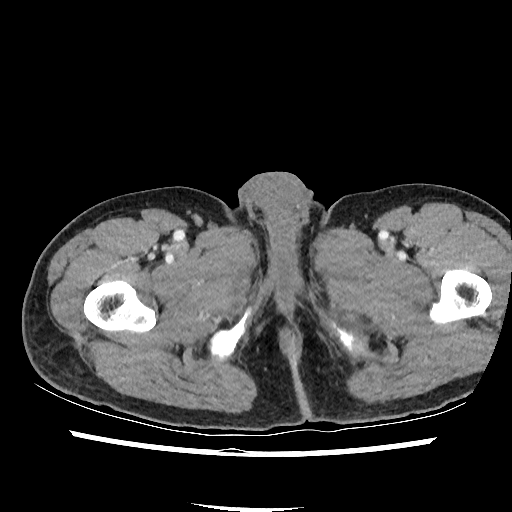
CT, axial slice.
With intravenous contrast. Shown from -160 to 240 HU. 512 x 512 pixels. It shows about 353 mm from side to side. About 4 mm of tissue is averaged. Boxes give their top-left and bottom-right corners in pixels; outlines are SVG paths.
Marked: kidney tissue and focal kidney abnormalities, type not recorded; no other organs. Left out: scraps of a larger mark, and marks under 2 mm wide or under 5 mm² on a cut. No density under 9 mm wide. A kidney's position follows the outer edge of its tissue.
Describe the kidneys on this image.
No kidney is on this slice, which lies roughly 25 cm below the level of the kidneys.